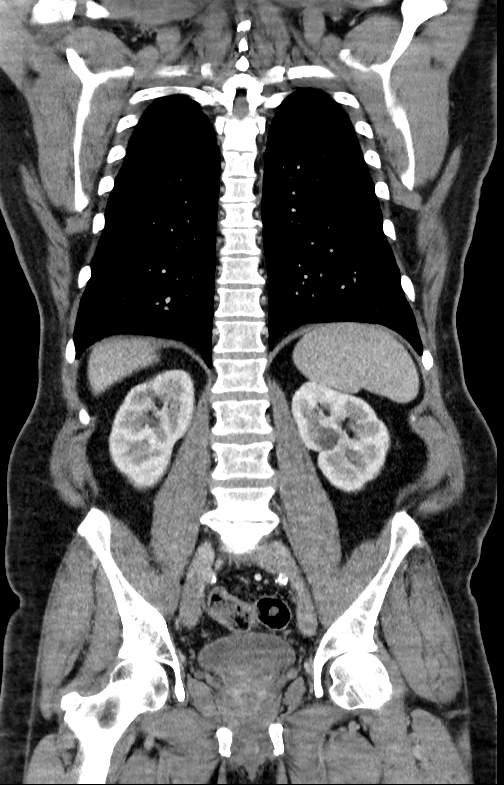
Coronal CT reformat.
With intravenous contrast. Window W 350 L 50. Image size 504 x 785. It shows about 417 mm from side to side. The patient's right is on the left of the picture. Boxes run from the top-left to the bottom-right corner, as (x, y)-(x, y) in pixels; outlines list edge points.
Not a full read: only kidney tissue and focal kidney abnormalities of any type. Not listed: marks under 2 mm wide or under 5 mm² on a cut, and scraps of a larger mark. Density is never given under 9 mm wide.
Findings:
Right kidney tissue: (107, 368)-(196, 489). Left kidney (290, 379)-(392, 494).
Abnormality of the left kidney, medial mid portion, 19 mm, at (316, 427)-(340, 451); attenuation near 20 HU, hypodense to the adjacent parenchyma (115 HU).
The right kidney shows no marked abnormality here.